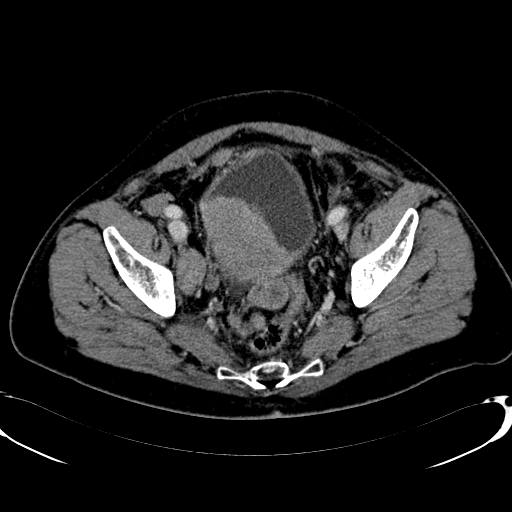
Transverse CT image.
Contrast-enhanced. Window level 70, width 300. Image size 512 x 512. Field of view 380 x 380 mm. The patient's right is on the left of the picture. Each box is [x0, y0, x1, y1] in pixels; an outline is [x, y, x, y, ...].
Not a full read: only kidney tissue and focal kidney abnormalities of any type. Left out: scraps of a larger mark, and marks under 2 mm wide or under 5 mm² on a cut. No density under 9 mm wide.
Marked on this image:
The slice lies below the level of the kidneys, by roughly 13 cm; no kidney tissue is cut.